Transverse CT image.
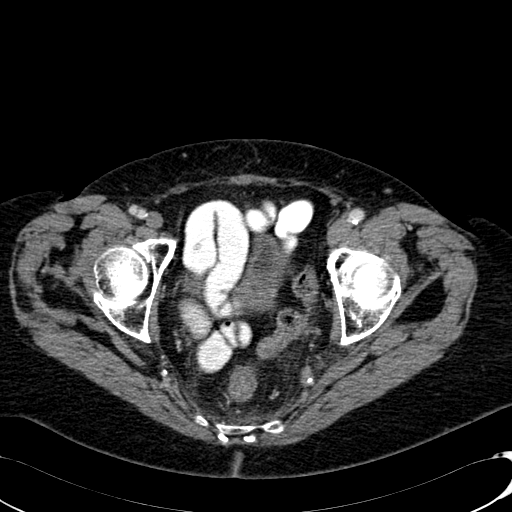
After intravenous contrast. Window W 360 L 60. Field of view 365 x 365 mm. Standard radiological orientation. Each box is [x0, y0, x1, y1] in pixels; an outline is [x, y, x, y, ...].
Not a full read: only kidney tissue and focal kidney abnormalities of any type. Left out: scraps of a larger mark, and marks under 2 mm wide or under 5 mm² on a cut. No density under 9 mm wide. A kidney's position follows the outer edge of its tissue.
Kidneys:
The slice lies below the level of the kidneys, by about 12 cm; no kidney tissue is cut.